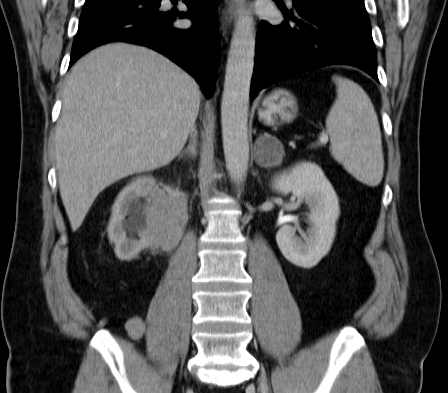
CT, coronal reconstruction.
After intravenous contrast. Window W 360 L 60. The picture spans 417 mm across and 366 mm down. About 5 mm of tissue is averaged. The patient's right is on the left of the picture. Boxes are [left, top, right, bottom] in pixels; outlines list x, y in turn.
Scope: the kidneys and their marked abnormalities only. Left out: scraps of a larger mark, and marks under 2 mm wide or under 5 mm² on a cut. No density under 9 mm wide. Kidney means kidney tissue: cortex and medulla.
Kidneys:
Right kidney tissue: outline [141, 177, 151, 177, 155, 179, 156, 186, 153, 189, 157, 191, 154, 196, 147, 196, 132, 205, 130, 213, 123, 223, 123, 224, 129, 237, 137, 237, 144, 226, 147, 225, 147, 235, 145, 236, 148, 237, 153, 250, 145, 251, 141, 253, 138, 257, 130, 261, 125, 261, 121, 260, 116, 254, 114, 244, 108, 236, 109, 224, 111, 220, 114, 203, 120, 192, 133, 180]. Left kidney [272, 161, 341, 271].
6.2 x 3.7 cm abnormality of the right kidney, medial part, outline [170, 188, 177, 188, 187, 198, 186, 211, 188, 214, 186, 216, 186, 222, 183, 227, 182, 233, 170, 246, 170, 247, 172, 248, 171, 250, 153, 251, 148, 238, 145, 237, 147, 233, 147, 218, 152, 217, 154, 216, 152, 214, 148, 214, 151, 200, 153, 199, 157, 191, 162, 191]; mean about 65 HU, close to the kidney tissue beside it (about 65 HU).
The left kidney shows no marked abnormality here.